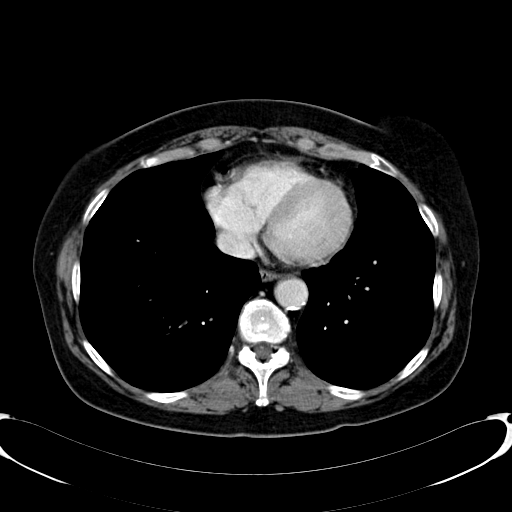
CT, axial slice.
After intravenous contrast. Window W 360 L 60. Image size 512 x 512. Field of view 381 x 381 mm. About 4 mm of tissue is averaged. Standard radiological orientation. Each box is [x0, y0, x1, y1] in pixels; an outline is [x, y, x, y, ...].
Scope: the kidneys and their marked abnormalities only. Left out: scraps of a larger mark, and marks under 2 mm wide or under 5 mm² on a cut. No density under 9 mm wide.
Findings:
No kidney is on this slice, which lies roughly 6 cm above the level of the kidney.